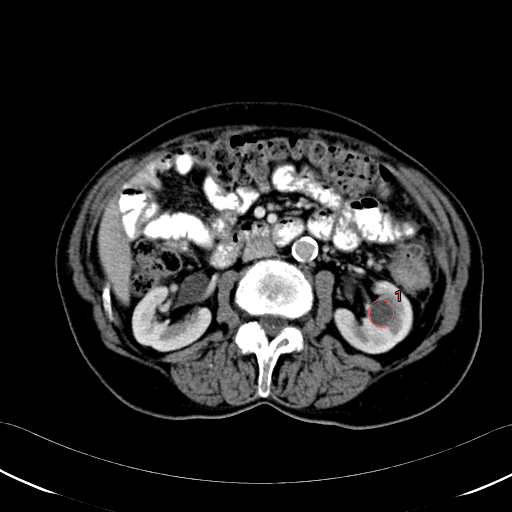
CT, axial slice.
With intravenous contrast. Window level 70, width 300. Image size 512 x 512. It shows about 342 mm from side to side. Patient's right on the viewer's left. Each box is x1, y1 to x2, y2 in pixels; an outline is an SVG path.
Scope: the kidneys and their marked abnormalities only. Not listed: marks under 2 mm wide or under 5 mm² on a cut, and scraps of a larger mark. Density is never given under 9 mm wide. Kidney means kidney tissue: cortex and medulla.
The right renal parenchyma is at x1=130 y1=284 x2=213 y2=354, cut through its middle third. Left kidney tissue: outline M377 281H389L390 283L397 286L403 292V294L409 299L410 306L412 307L413 322L409 334L403 340L399 341L391 350L380 354H371L356 349L344 340L343 336L340 334L337 326L335 325L334 314L337 308H346L355 316V318L360 323H361L362 320L370 315L374 323L381 326L386 324L392 316V309L390 305L386 302H377L379 296L374 290V286L376 285Z, at the level of its middle third.
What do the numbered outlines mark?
1. The left kidney has a focal lesion of 16 x 15 mm, attenuation near 20 HU, darker than the nearby kidney tissue (about 105 HU).